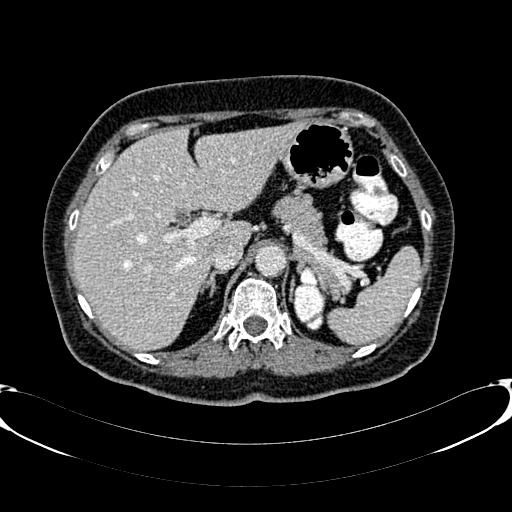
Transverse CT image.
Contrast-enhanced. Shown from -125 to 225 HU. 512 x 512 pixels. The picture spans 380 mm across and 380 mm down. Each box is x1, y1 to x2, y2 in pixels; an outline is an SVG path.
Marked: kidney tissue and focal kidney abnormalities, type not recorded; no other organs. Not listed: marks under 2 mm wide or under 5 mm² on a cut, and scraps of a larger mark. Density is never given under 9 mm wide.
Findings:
This slice is less than 3 cm above the level of the kidney and shows no kidney.